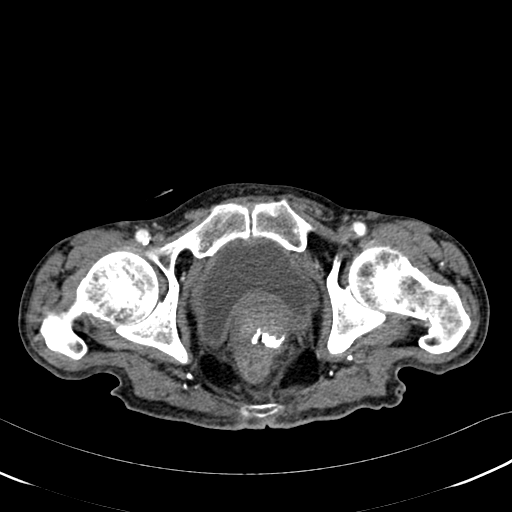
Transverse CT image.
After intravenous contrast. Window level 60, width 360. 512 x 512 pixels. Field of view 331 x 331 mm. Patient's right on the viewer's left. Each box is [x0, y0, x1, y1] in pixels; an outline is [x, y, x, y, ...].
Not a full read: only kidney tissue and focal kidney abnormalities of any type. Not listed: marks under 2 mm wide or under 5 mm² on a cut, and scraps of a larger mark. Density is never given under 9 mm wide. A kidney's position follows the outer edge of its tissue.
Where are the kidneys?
The slice lies below the level of the kidneys, by roughly 20 cm; no kidney tissue is cut.
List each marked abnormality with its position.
None.